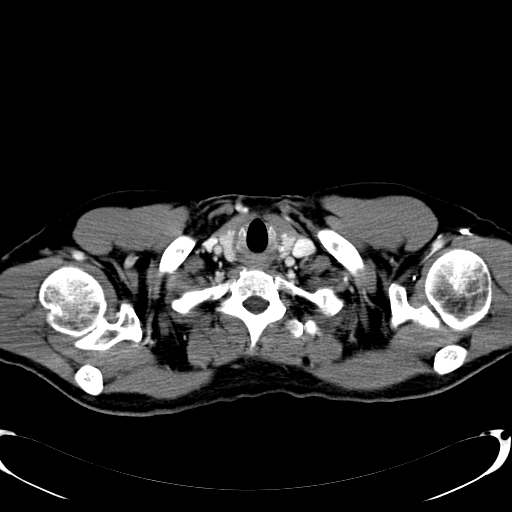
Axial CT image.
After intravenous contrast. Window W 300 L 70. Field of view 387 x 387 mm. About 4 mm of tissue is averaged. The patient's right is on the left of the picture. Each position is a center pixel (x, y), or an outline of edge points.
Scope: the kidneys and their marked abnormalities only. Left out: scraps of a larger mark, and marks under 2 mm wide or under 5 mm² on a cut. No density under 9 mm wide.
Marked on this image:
The slice lies above the level of the kidney, by roughly 25 cm; no kidney tissue is cut.